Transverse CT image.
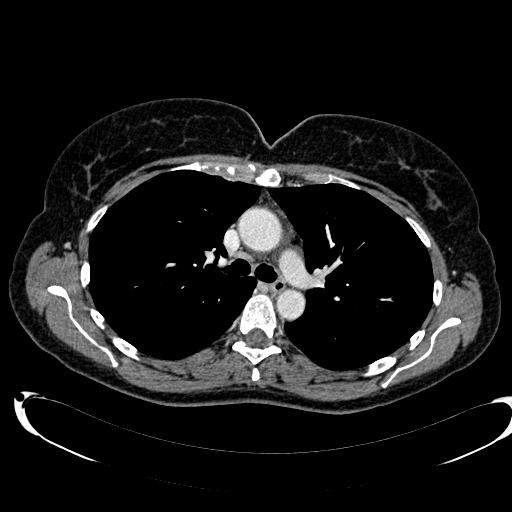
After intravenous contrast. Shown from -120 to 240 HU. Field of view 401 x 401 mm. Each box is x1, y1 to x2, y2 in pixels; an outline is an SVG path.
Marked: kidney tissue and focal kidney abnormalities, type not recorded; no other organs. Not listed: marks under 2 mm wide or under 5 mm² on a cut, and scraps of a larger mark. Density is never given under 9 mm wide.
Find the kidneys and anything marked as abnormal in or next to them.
This slice is roughly 18 cm above the level of the kidneys and shows no kidney.